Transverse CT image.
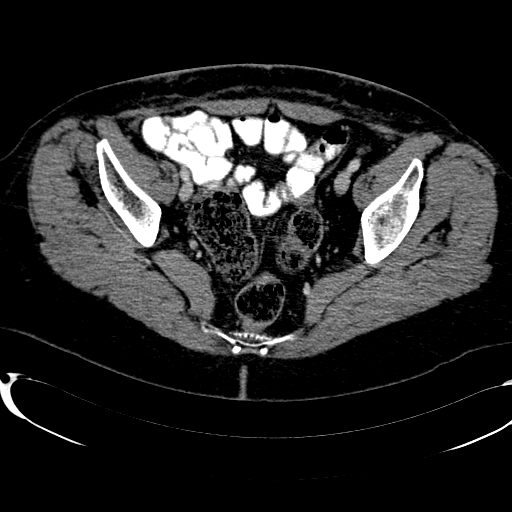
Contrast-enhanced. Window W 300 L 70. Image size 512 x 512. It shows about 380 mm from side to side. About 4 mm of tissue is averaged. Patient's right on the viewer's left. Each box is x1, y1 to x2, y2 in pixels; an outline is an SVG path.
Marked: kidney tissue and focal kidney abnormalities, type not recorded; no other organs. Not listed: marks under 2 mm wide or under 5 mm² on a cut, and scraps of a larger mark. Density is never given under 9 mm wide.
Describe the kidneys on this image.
The slice lies below the level of the kidneys, by about 9 cm; no kidney tissue is cut.